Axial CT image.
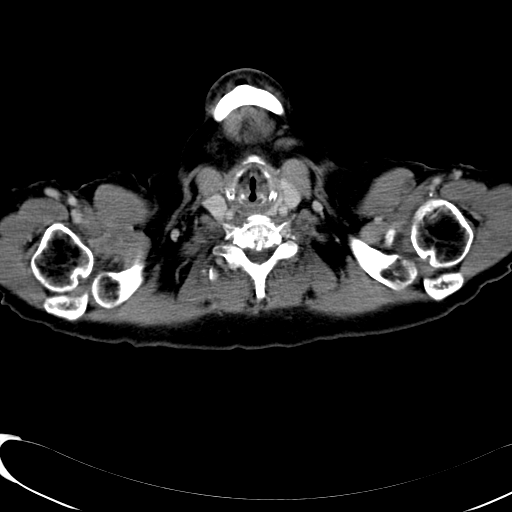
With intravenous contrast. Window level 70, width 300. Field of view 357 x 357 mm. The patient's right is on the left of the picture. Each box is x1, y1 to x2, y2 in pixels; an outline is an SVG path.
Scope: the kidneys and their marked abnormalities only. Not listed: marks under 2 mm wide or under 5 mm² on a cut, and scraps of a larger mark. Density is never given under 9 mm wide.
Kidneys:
No kidney is on this slice, which lies about 27 cm above the level of the kidneys.